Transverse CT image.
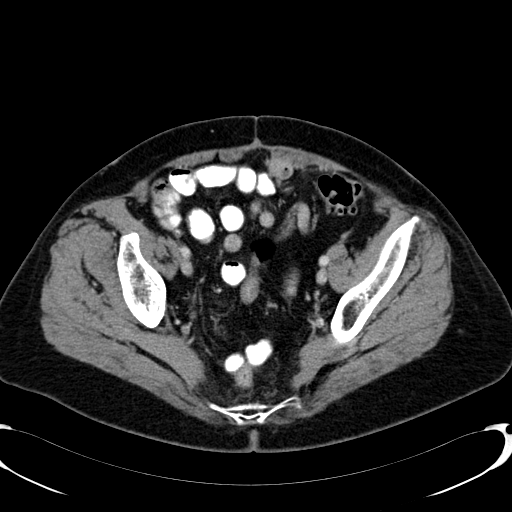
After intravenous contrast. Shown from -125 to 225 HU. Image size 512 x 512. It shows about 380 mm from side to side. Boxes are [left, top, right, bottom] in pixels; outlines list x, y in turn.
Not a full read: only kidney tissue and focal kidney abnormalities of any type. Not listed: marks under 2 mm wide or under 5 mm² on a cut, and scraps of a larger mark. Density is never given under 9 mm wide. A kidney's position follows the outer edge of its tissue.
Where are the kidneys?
The slice lies below the level of the kidneys, by about 11 cm; no kidney tissue is cut.
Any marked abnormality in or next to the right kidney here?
No.
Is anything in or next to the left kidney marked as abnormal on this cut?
No.